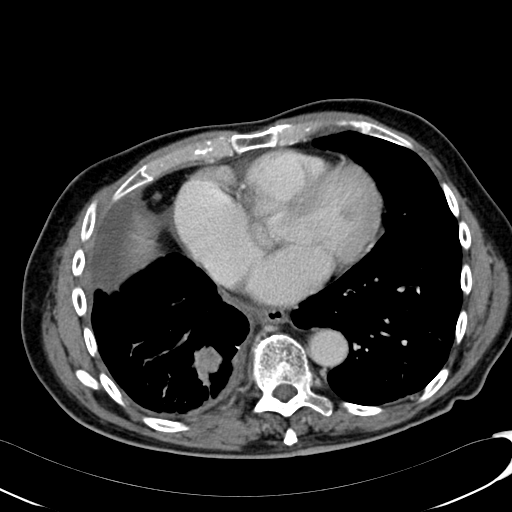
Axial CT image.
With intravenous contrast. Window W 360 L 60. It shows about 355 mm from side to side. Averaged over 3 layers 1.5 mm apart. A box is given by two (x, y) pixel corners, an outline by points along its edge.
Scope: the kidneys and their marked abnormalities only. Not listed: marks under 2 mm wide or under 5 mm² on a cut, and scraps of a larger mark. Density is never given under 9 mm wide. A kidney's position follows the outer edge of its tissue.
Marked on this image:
The slice lies above the level of the kidneys, by roughly 8 cm; no kidney tissue is cut.